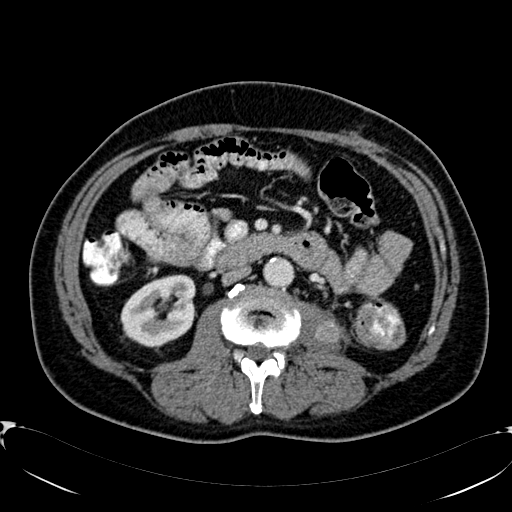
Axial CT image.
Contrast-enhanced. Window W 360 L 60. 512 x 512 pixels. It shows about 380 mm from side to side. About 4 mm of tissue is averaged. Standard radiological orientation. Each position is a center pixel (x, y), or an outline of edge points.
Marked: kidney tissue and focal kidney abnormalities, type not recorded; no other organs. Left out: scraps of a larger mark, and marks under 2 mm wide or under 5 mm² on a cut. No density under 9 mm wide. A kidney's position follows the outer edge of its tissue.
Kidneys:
Right kidney tissue: outline (176, 275) (187, 276) (195, 285) (195, 295) (193, 298) (185, 299) (192, 300) (192, 303) (187, 303) (186, 301) (185, 303) (193, 304) (195, 312) (190, 328) (179, 337) (161, 345) (148, 346) (141, 344) (140, 342) (129, 336) (124, 328) (124, 322) (122, 322) (122, 312) (124, 305) (126, 306) (131, 298) (148, 284) (158, 280) (165, 279) (169, 276). There is no left kidney.
No focal abnormality is marked in the right kidney on this image.